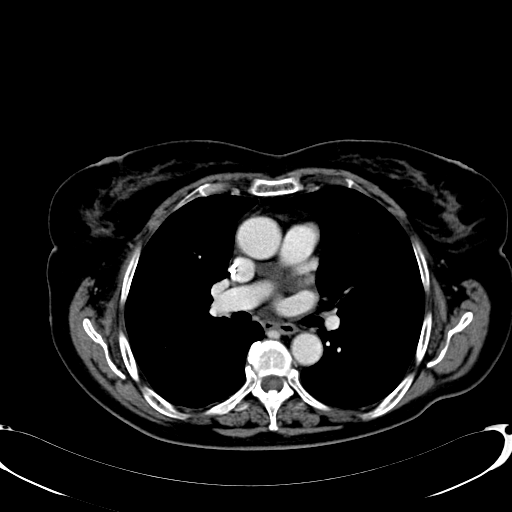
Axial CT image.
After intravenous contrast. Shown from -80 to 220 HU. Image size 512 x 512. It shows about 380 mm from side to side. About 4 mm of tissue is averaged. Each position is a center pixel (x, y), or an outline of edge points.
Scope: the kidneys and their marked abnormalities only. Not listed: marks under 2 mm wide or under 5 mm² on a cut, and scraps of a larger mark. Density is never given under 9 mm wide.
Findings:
No kidney is on this slice, which lies roughly 14 cm above the level of the kidneys.